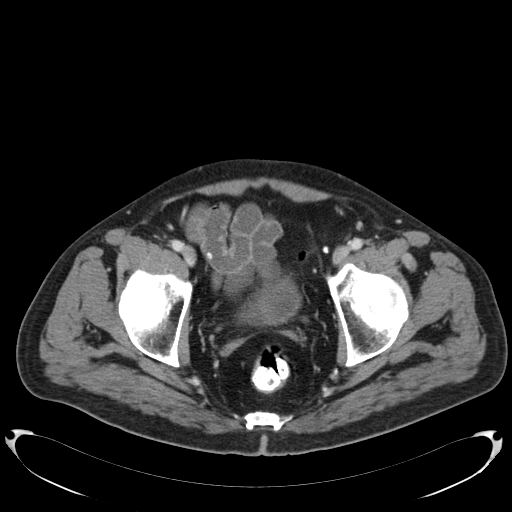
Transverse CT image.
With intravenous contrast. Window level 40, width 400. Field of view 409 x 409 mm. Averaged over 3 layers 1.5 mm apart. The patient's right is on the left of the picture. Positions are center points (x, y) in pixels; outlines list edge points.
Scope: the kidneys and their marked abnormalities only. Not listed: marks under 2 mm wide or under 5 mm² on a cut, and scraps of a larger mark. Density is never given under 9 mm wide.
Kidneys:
The slice lies below the level of the kidneys, by roughly 16 cm; no kidney tissue is cut.